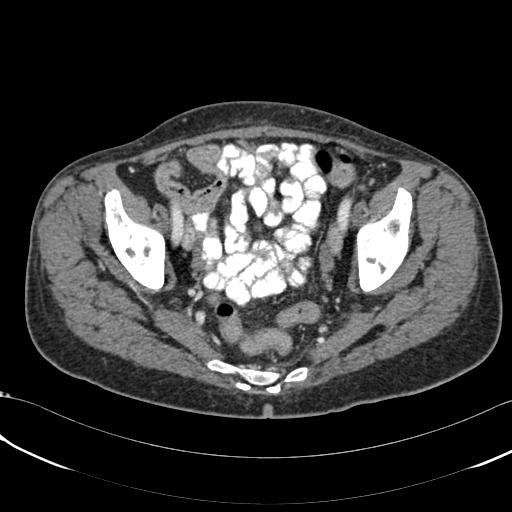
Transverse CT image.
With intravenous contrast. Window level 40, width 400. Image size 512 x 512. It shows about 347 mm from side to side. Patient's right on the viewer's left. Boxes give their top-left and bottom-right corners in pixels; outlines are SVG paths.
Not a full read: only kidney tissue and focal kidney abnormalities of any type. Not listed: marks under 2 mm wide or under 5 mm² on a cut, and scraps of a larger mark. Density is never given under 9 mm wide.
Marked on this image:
No kidney is on this slice, which lies roughly 10 cm below the level of the kidneys.